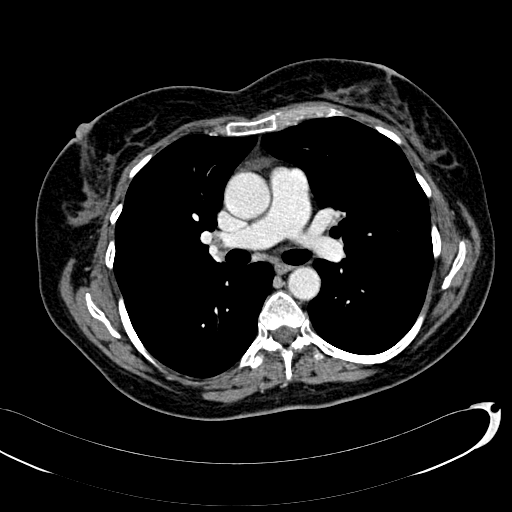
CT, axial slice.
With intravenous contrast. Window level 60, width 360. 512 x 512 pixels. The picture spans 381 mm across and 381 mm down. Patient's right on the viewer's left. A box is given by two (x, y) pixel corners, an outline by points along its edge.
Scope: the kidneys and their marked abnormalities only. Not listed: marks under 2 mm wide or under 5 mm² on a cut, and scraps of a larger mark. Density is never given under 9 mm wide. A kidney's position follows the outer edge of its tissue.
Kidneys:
No kidney is on this slice, which lies about 16 cm above the level of the kidneys.